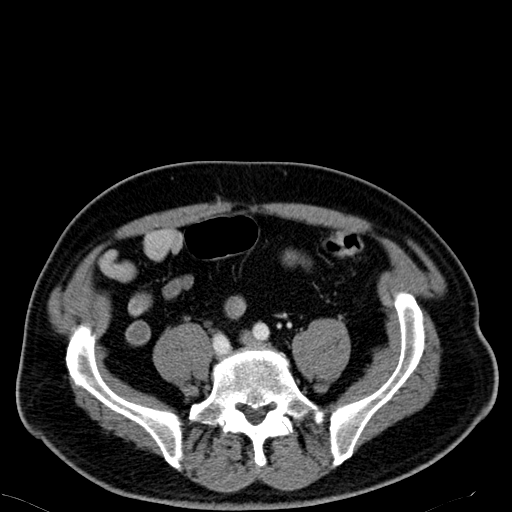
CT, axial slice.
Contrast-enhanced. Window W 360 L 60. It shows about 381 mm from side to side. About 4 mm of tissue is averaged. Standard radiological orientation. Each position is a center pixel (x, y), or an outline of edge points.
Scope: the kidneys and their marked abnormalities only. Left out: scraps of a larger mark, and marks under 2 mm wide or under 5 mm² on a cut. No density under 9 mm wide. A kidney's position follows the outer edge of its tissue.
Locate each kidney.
The slice lies below the level of the kidneys, by roughly 7 cm; no kidney tissue is cut.
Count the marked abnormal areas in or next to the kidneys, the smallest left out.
None.